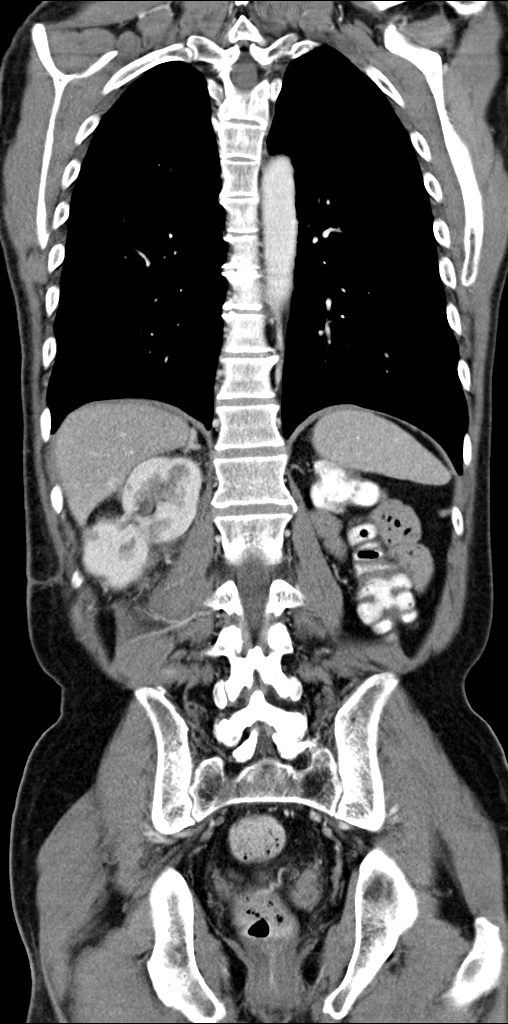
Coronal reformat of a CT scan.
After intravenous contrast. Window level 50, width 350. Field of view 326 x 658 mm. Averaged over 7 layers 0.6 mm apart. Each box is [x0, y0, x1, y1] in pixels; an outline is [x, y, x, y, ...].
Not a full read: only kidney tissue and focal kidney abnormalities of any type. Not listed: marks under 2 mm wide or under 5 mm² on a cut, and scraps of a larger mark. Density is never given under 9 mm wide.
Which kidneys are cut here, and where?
Right kidney tissue: outline [155, 457, 185, 458, 194, 462, 197, 465, 202, 474, 202, 482, 196, 514, 195, 517, 191, 520, 191, 524, 187, 527, 184, 534, 178, 541, 166, 542, 163, 544, 152, 546, 151, 551, 160, 554, 155, 560, 152, 560, 150, 562, 150, 568, 139, 581, 129, 586, 115, 586, 111, 584, 102, 574, 91, 573, 86, 570, 84, 562, 86, 542, 94, 541, 98, 538, 93, 531, 94, 526, 99, 523, 113, 523, 120, 517, 124, 505, 123, 493, 131, 473, 141, 463]. No left kidney on this image.
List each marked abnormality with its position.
- The right kidney has a lesion of 10 mm, lateral interpolar region, at [82, 528, 99, 542].
- The right kidney has a lesion of 9 mm, at [155, 519, 171, 525].
- Right renal lesion, at [160, 540, 179, 548]; only its edge is cut here.